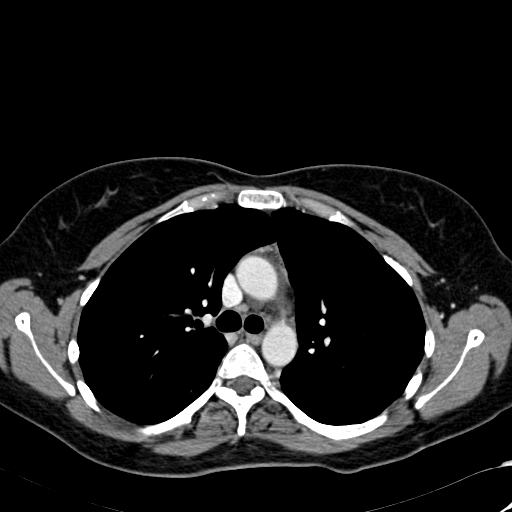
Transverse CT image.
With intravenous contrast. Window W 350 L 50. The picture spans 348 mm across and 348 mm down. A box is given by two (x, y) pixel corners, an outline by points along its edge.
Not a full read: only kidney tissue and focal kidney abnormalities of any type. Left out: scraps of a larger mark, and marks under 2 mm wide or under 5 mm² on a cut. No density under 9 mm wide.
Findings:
The slice lies above the level of the kidneys, by roughly 17 cm; no kidney tissue is cut.